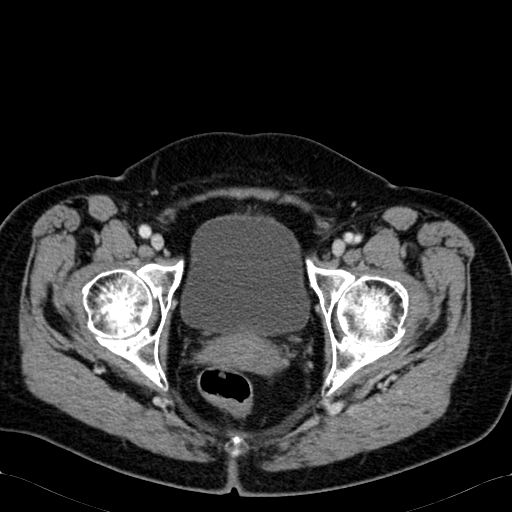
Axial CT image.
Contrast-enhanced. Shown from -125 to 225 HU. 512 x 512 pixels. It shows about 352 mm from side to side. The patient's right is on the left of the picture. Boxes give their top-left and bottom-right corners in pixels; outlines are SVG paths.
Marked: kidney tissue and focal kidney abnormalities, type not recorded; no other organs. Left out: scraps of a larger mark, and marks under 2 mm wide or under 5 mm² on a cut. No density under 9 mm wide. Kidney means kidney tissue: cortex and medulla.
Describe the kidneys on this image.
No kidney is on this slice, which lies roughly 16 cm below the level of the kidney.